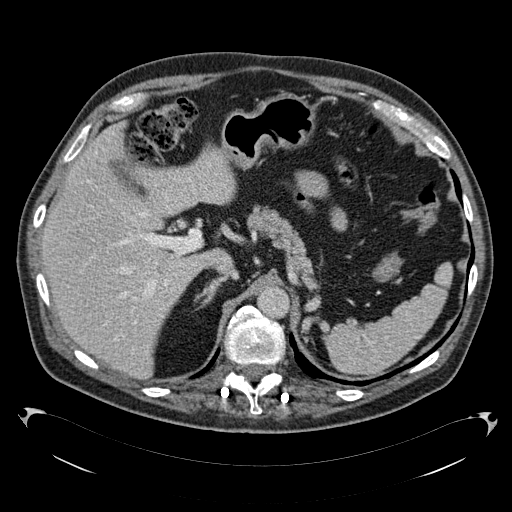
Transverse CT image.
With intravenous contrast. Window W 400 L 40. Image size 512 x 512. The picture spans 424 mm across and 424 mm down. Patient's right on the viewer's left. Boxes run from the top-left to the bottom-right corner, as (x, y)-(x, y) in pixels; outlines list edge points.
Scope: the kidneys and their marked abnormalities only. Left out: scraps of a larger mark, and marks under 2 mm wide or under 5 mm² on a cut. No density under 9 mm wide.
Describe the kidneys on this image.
No kidney is on this slice, which lies less than 3 cm above the level of the kidney.